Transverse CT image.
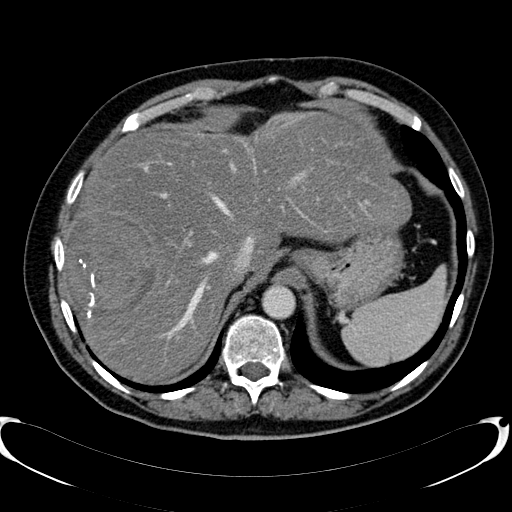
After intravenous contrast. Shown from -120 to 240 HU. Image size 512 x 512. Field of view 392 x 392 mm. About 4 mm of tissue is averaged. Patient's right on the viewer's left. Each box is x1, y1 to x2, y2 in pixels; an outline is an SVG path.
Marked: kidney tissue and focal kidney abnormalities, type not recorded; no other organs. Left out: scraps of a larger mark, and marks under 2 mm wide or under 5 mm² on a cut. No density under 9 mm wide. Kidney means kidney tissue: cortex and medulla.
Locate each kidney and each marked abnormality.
This slice is about 3 cm above the level of the kidneys and shows no kidney.